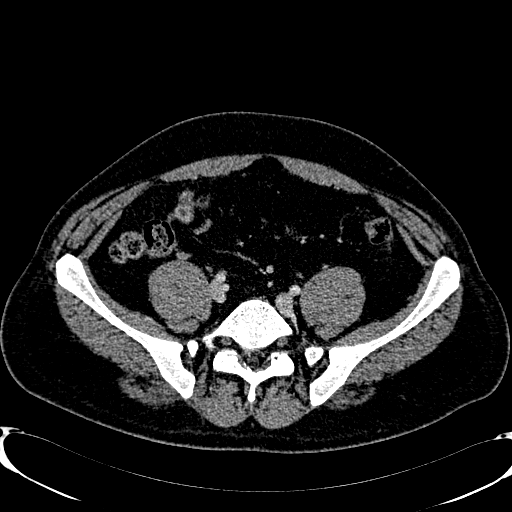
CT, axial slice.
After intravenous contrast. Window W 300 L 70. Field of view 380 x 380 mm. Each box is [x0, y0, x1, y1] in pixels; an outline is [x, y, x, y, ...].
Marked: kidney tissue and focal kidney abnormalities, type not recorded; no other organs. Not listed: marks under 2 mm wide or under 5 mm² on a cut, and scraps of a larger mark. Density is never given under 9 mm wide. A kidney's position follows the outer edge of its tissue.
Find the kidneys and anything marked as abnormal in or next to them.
This slice is about 11 cm below the level of the kidneys and shows no kidney.